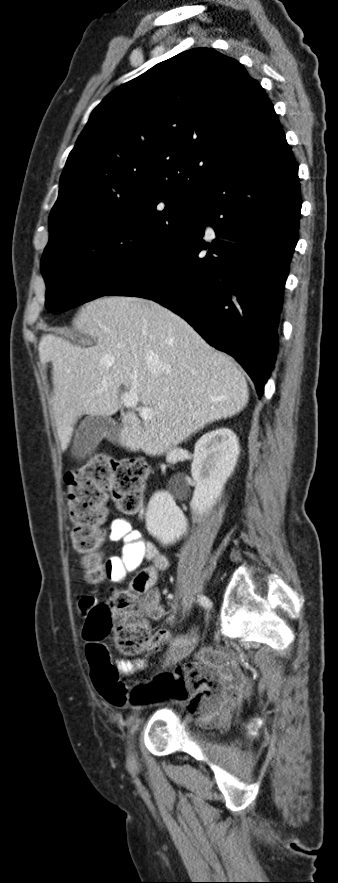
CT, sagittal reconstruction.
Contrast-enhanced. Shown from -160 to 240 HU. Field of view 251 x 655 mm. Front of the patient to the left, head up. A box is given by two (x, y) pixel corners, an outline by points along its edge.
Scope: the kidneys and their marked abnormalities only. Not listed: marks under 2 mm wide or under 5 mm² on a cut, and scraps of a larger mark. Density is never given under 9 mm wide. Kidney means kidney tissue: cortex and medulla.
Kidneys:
Right kidney tissue: in two parts, outline (159, 491) (166, 491) (171, 495) (174, 502) (183, 512) (187, 520) (187, 529) (182, 537) (174, 543) (165, 546) (153, 537) (147, 530) (146, 522) (147, 510) (150, 500) (152, 496) and outline (218, 427) (228, 427) (236, 434) (240, 446) (239, 456) (233, 472) (226, 483) (221, 496) (216, 503) (205, 513) (195, 514) (193, 512) (192, 507) (195, 485) (191, 473) (194, 448) (200, 437).